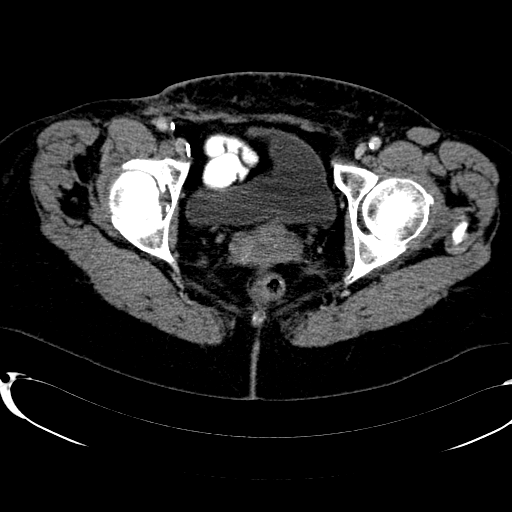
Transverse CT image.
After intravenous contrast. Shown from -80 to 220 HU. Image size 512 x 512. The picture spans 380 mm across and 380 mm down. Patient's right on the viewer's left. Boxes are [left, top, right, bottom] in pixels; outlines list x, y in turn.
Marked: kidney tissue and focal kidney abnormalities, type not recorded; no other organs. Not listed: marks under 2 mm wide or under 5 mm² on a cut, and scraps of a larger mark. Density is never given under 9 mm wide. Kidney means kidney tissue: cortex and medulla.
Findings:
This slice is about 13 cm below the level of the kidneys and shows no kidney.